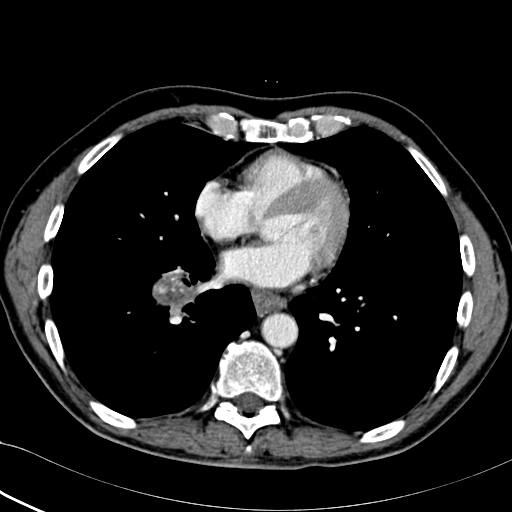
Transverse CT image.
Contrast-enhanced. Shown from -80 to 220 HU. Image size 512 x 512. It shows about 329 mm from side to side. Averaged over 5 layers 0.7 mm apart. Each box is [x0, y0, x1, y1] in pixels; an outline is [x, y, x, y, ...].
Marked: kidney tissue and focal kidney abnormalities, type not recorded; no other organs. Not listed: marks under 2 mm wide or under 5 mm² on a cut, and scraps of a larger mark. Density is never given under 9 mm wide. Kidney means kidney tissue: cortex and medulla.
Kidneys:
This slice is about 10 cm above the level of the kidney and shows no kidney.